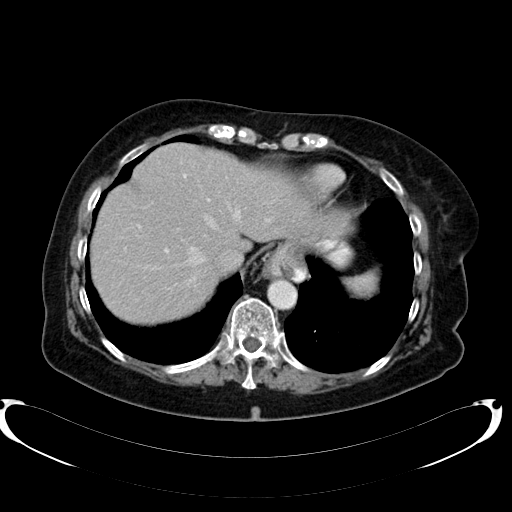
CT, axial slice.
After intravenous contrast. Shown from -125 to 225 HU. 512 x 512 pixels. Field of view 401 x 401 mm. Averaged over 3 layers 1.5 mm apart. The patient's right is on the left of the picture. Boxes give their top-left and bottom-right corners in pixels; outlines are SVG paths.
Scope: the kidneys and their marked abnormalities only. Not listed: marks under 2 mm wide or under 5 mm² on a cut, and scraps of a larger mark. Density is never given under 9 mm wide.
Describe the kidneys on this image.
This slice is about 3 cm above the level of the kidneys and shows no kidney.